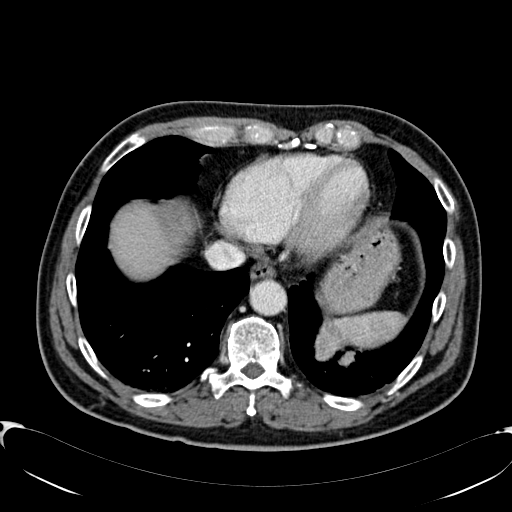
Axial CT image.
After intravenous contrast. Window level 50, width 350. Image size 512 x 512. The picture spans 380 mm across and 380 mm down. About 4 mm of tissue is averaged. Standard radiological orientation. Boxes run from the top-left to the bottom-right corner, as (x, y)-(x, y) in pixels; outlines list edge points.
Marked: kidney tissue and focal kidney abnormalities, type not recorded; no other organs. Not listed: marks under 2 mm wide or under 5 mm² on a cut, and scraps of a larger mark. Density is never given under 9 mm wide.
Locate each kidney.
This slice is about 5 cm above the level of the kidney and shows no kidney.
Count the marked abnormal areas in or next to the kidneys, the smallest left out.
None.